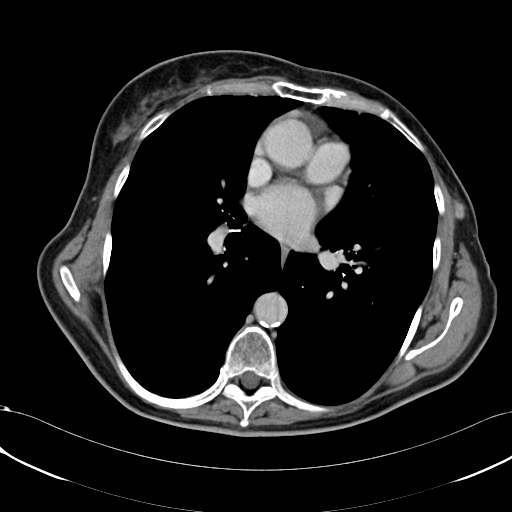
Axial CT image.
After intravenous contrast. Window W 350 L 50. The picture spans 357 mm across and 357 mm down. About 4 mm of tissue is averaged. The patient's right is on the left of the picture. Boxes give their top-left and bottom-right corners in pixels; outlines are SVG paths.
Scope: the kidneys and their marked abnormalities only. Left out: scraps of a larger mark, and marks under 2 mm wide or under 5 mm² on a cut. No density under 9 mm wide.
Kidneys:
The slice lies above the level of the kidneys, by about 15 cm; no kidney tissue is cut.